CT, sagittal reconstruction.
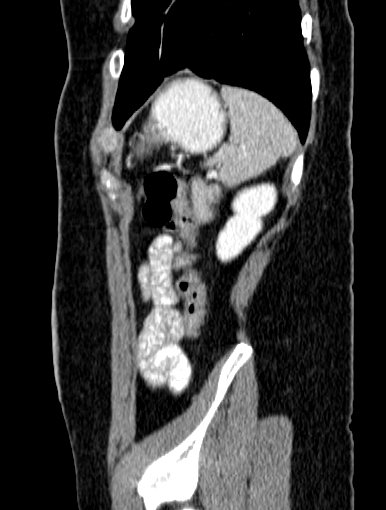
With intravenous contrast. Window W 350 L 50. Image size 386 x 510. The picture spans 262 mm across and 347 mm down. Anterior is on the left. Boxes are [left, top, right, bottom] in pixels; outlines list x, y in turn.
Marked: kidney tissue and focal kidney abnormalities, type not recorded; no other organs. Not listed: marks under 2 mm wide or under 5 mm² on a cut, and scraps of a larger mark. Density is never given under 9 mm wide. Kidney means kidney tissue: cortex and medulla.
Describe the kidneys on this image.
Left kidney [214, 183, 279, 265].
No focal abnormality is marked in the left kidney on this image.